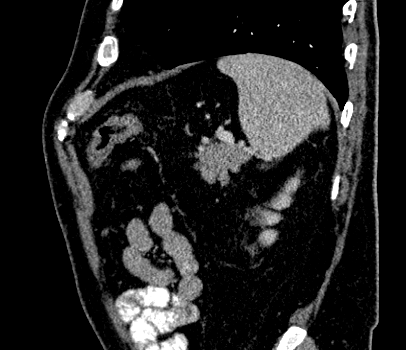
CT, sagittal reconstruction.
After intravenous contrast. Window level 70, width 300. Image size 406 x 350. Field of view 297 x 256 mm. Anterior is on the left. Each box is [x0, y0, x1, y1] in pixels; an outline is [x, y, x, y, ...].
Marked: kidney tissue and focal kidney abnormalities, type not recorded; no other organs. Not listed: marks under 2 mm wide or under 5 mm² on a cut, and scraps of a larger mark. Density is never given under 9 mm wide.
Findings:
Left kidney tissue: in three parts, [259, 211, 282, 227], [259, 228, 278, 247] and outline [293, 178, 298, 179, 298, 187, 297, 189, 294, 190, 290, 194, 289, 204, 284, 208, 276, 209, 274, 201, 290, 180].
No focal lesion is recorded in the left kidney on this cut.